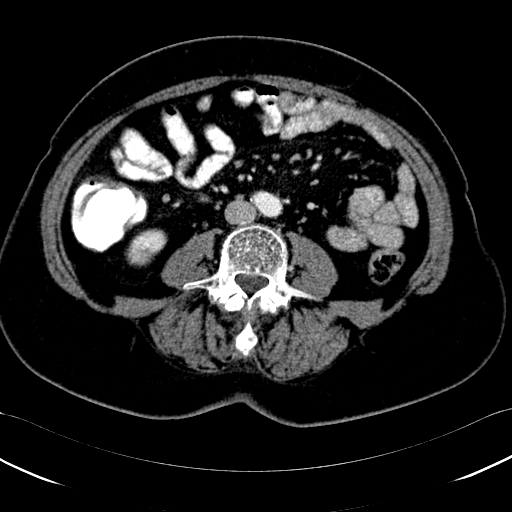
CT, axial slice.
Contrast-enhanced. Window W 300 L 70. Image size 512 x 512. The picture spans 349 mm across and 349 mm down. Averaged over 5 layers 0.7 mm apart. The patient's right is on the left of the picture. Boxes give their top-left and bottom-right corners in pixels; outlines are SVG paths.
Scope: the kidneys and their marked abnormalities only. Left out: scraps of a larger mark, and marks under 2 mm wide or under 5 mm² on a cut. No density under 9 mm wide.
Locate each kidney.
Right kidney x1=126 y1=225 x2=169 y2=268, cut through its lower third. The left kidney is not seen on this cut.
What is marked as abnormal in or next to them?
The right kidney shows no marked lesion here.